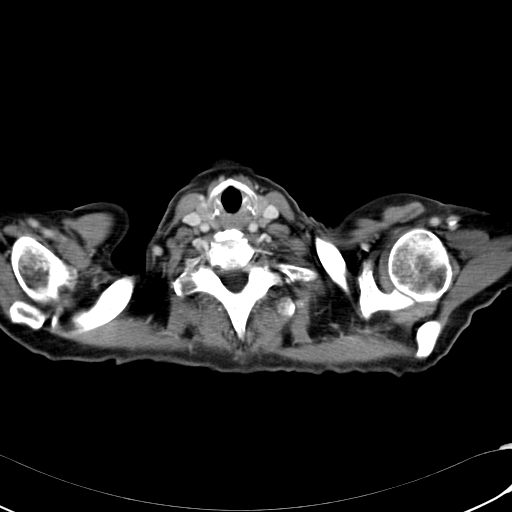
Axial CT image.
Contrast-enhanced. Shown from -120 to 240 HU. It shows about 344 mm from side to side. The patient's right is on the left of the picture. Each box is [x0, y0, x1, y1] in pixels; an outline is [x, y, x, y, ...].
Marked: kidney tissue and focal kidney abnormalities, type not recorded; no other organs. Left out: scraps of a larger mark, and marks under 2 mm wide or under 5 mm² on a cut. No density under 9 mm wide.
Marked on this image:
No kidney is on this slice, which lies about 24 cm above the level of the kidneys.